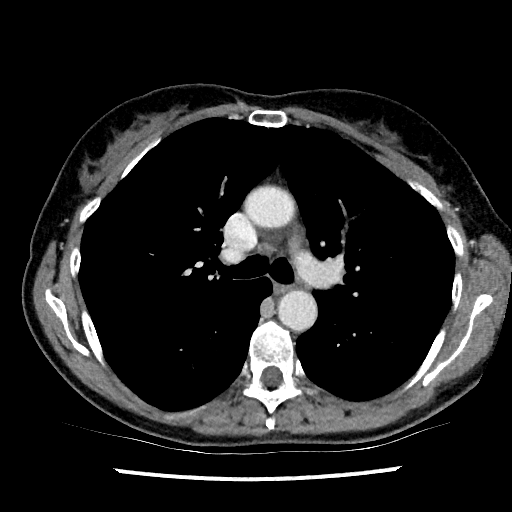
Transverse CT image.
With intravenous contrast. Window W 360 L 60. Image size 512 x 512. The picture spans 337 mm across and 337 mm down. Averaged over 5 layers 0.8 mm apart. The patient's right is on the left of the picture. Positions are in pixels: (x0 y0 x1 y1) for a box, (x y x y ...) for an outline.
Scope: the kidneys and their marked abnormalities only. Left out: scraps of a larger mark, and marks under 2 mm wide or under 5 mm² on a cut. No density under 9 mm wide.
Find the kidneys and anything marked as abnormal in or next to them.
This slice is about 17 cm above the level of the kidneys and shows no kidney.